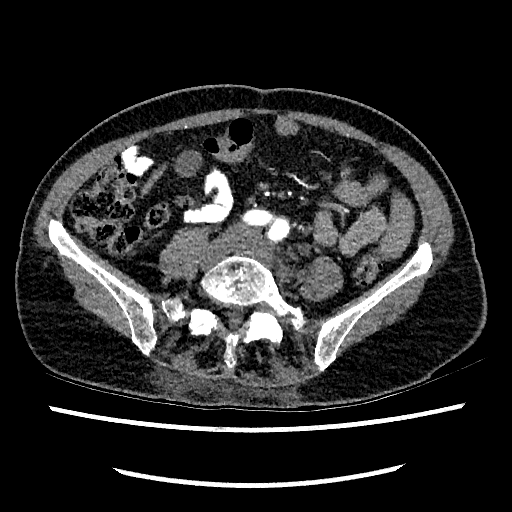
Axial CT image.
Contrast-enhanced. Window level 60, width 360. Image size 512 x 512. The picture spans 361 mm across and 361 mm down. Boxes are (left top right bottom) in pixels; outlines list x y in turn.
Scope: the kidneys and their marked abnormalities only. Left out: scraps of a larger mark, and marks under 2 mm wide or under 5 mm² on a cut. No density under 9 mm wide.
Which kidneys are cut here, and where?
The slice lies below the level of the kidneys, by less than 3 cm; no kidney tissue is cut.
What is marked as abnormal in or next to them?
None.